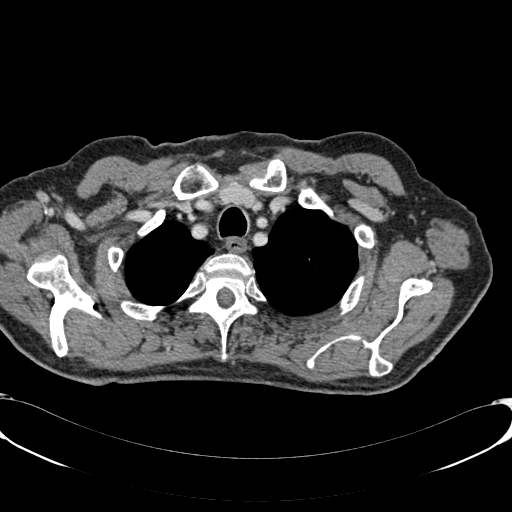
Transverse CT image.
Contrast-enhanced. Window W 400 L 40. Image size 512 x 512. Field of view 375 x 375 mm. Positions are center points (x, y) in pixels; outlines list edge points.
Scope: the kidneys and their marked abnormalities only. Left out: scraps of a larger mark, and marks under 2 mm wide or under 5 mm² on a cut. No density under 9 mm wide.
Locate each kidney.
The slice lies above the level of the kidneys, by roughly 24 cm; no kidney tissue is cut.
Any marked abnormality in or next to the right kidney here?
No.
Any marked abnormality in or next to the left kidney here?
No.